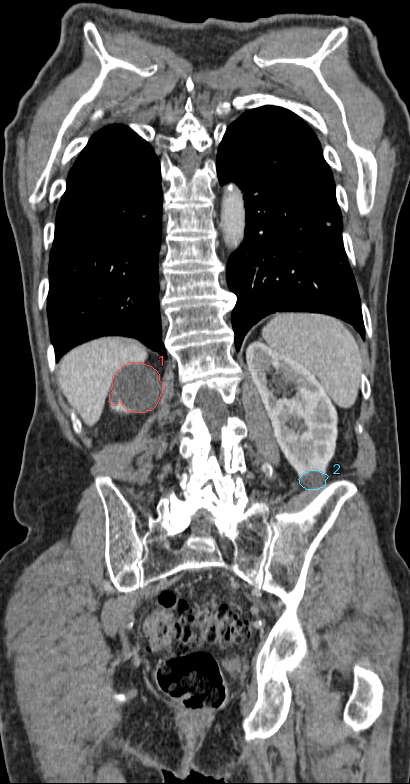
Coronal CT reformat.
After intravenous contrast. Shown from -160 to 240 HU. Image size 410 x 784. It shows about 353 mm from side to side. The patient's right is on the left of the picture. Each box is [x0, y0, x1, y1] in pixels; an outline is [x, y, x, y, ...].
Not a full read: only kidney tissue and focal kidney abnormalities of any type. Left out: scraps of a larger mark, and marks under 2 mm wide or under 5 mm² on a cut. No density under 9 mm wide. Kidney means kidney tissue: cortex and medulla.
Right kidney tissue: outline [118, 398, 124, 403, 126, 407, 129, 409, 134, 409, 136, 413, 135, 414, 119, 414, 116, 411, 114, 411, 112, 404, 115, 404, 117, 402]. Left kidney tissue: outline [257, 340, 265, 343, 269, 347, 269, 349, 274, 353, 281, 357, 287, 357, 289, 359, 292, 359, 295, 362, 301, 364, 307, 371, 310, 371, 310, 373, 318, 380, 317, 382, 321, 384, 325, 394, 328, 396, 330, 401, 335, 406, 338, 416, 336, 448, 334, 456, 331, 459, 327, 468, 327, 472, 324, 475, 317, 472, 311, 472, 309, 474, 305, 474, 303, 477, 299, 477, 297, 472, 287, 460, 279, 447, 270, 417, 266, 412, 262, 397, 260, 393, 257, 391, 257, 388, 253, 383, 253, 379, 248, 371, 247, 347, 250, 343].
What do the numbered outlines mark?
1. 47 by 44 mm abnormality of the right kidney, about 10 HU inside, lower than the kidney tissue beside it (about 75 HU).
2. Abnormality of the left kidney, lower pole, 23 by 14 mm, average density 10 HU, lower than the kidney tissue beside it (about 130 HU).